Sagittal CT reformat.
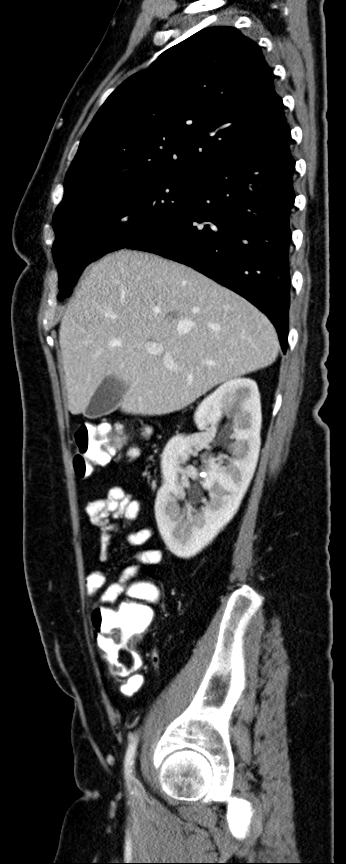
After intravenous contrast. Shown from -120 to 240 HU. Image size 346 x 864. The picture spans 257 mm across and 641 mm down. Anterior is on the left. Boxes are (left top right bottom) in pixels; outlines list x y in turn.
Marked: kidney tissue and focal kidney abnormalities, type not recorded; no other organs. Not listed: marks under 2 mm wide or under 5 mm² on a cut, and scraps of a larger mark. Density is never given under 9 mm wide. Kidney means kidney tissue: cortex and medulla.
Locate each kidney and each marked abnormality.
Right kidney tissue: outline (238 378 253 379 259 388 259 393 261 396 262 429 261 449 259 452 258 463 249 487 235 516 216 536 209 546 192 558 181 558 172 554 165 547 155 523 154 502 162 480 160 475 160 460 168 441 178 435 184 435 187 438 187 442 190 448 199 452 199 455 196 456 189 455 181 464 181 468 177 477 177 482 181 490 181 500 178 504 180 513 183 516 189 516 195 513 204 512 207 508 207 504 209 501 206 490 207 473 203 462 204 457 211 456 214 462 219 465 229 465 232 461 232 452 235 442 232 435 233 429 229 426 232 421 230 419 222 418 216 430 205 432 199 430 196 427 193 414 200 403 220 385 227 381).
No focal abnormality is marked in the right kidney on this image.